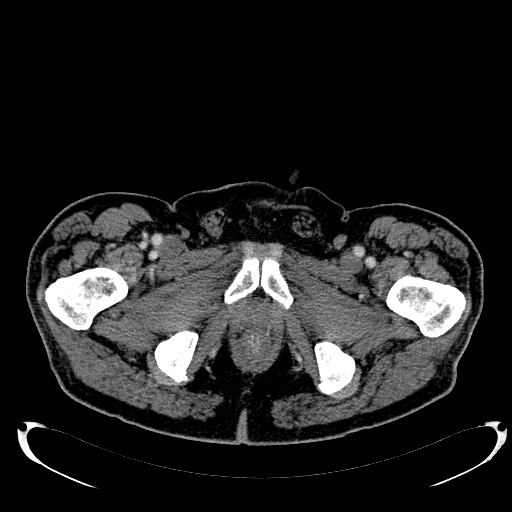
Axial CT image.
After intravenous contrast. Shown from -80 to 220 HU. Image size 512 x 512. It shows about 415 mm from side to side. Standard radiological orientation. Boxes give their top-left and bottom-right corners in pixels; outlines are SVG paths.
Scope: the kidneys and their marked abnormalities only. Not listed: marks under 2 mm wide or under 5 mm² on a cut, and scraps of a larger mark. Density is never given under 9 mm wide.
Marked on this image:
No kidney is on this slice, which lies roughly 20 cm below the level of the kidneys.